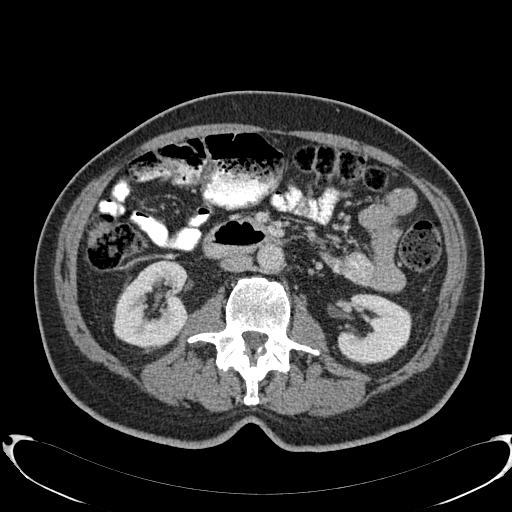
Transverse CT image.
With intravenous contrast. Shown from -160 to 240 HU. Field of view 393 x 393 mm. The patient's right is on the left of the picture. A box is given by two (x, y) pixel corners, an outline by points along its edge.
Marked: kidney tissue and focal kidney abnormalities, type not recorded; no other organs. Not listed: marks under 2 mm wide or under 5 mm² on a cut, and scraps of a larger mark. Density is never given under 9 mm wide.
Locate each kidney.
Right kidney (113, 259)-(190, 350). Left kidney (337, 292)-(412, 364); the slice crosses its middle third.
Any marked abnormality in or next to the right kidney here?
No. No focal abnormality is marked in the right kidney on this image.
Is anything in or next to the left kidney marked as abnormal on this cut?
No. No abnormality is recorded in the left kidney on this cut.